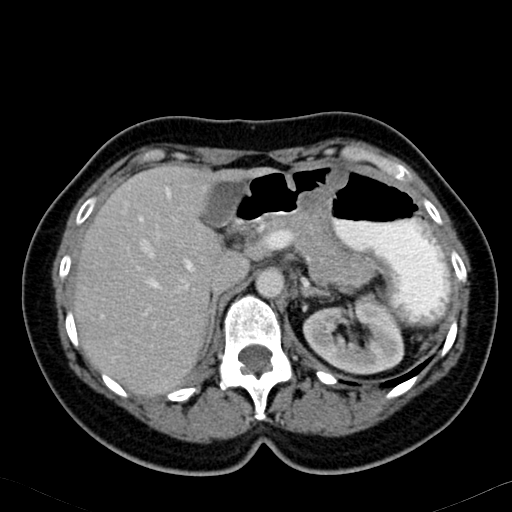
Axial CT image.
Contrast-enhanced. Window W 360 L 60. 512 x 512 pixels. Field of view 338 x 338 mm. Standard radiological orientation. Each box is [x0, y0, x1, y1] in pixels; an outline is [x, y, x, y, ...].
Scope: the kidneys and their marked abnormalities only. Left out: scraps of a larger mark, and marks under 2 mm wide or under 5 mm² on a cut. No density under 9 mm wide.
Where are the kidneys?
No right kidney on this image. Left kidney tissue: [301, 298, 406, 376].
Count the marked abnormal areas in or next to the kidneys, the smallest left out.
None.
No focal abnormality is marked in the left kidney on this image.